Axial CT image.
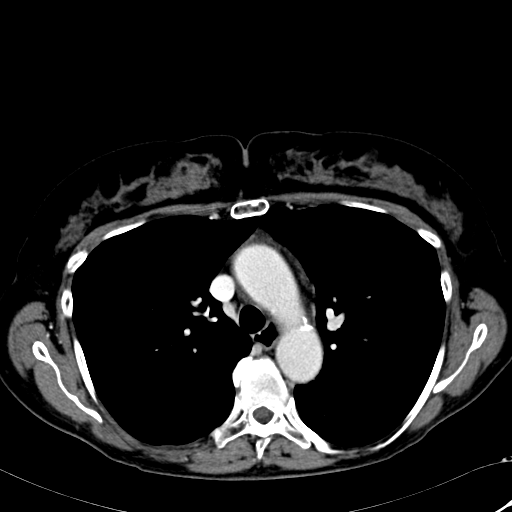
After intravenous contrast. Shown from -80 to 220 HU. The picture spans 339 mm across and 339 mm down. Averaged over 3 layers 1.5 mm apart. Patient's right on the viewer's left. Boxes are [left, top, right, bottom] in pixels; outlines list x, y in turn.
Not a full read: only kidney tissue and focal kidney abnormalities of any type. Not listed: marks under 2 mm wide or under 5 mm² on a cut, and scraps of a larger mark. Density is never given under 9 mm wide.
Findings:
This slice is about 17 cm above the level of the kidney and shows no kidney.